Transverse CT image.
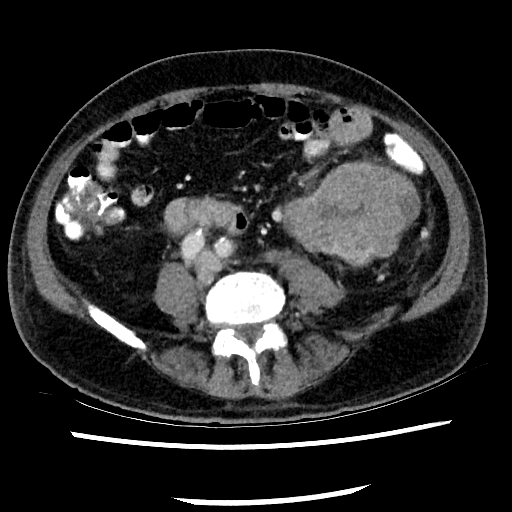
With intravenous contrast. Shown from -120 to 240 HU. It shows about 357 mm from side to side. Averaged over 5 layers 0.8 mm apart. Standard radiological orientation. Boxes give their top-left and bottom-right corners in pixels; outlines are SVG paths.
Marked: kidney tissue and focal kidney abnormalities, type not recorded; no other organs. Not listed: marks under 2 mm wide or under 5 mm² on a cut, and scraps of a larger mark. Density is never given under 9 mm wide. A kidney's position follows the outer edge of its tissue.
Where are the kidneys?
The right kidney is not seen on this cut. On the left, this cut meets only the abnormality; it joins the kidney tissue on other slices.
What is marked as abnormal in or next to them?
96 by 72 mm abnormality of the left kidney, outline M362 159H370L380 165L397 170L411 181L420 198V210L417 217L411 224L401 230L398 248L390 256L380 255L368 262L361 264H352L344 262L333 255L312 252L296 241L286 229L284 224V215L286 208L294 202L302 200L310 195L330 174L342 165L350 161Z; attenuation near 70 HU.